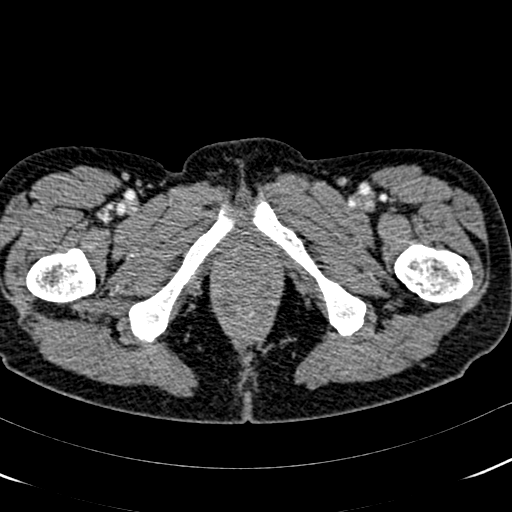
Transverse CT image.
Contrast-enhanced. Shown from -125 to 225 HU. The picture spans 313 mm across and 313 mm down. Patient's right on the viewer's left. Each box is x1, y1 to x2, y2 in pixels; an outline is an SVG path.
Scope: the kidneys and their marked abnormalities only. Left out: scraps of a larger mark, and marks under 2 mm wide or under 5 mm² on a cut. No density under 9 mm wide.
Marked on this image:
This slice is roughly 21 cm below the level of the kidneys and shows no kidney.